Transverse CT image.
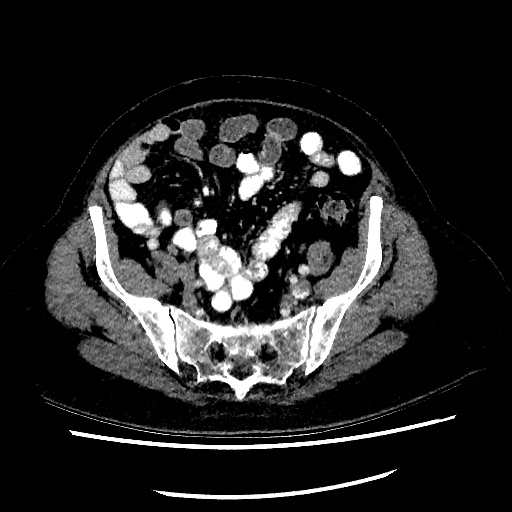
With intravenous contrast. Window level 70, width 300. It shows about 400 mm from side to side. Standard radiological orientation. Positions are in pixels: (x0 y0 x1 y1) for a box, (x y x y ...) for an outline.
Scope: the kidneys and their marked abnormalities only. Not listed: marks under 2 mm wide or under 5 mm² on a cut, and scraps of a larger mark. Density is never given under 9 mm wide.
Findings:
No kidney is on this slice, which lies about 6 cm below the level of the kidneys.